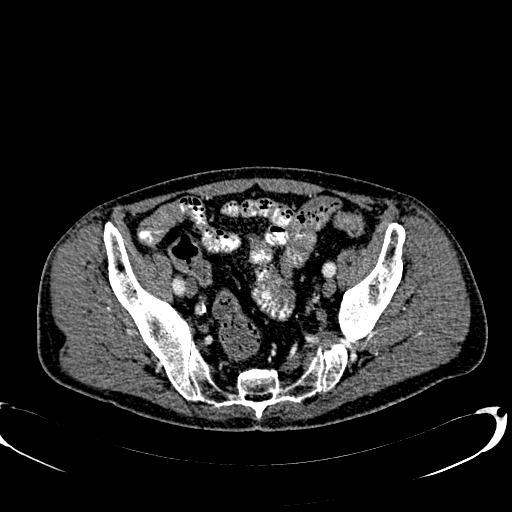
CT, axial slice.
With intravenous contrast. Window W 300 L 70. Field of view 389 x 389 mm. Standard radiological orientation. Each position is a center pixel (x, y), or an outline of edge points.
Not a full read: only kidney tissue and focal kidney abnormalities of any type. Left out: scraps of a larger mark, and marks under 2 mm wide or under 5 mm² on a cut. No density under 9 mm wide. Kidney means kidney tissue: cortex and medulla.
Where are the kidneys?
No kidney is on this slice, which lies roughly 11 cm below the level of the kidney.
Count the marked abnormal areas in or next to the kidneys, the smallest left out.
None.